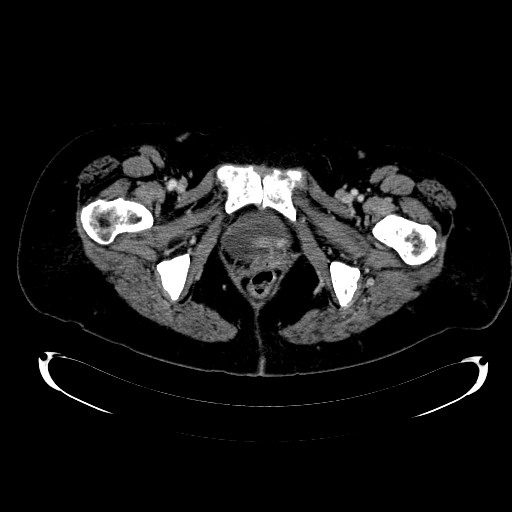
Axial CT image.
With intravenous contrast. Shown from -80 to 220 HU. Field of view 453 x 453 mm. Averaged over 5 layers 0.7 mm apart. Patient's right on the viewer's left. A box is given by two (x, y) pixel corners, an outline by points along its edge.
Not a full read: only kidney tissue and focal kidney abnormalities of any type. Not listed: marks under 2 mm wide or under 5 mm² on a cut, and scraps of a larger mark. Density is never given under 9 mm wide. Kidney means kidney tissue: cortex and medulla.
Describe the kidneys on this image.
This slice is about 18 cm below the level of the kidneys and shows no kidney.